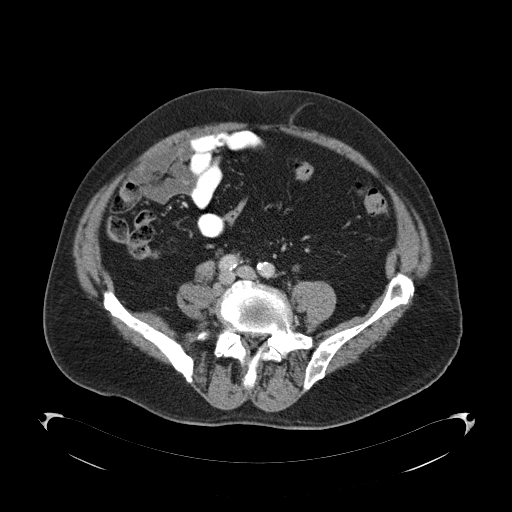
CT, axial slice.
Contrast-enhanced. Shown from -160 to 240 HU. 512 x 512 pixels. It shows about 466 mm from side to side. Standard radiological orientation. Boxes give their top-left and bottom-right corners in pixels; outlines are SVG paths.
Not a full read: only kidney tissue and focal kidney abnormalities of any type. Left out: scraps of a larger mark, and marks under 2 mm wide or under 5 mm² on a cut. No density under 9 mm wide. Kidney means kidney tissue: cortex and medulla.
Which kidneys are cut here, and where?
This slice is about 7 cm below the level of the kidneys and shows no kidney.
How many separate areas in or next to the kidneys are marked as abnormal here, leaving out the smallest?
None.